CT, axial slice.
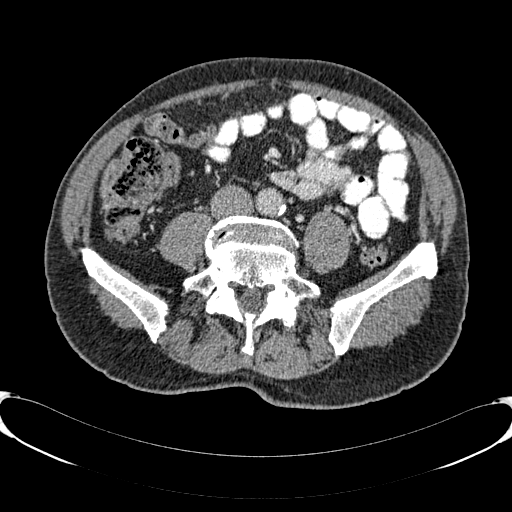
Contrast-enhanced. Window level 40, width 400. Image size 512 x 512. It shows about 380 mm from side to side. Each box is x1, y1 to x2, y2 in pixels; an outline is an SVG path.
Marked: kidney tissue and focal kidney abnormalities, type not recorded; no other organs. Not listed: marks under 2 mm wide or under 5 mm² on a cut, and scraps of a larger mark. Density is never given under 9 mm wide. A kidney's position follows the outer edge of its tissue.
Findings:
The slice lies below the level of the kidneys, by roughly 3 cm; no kidney tissue is cut.